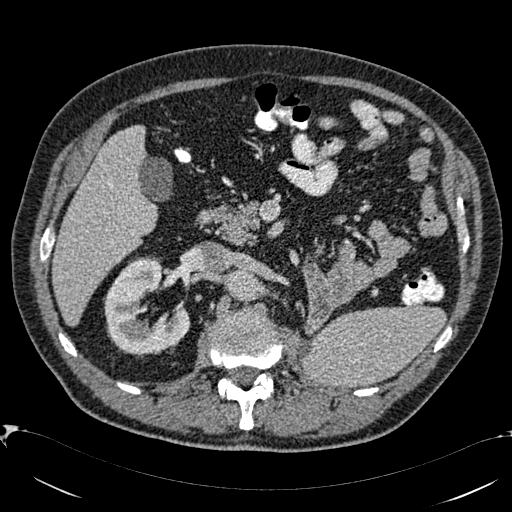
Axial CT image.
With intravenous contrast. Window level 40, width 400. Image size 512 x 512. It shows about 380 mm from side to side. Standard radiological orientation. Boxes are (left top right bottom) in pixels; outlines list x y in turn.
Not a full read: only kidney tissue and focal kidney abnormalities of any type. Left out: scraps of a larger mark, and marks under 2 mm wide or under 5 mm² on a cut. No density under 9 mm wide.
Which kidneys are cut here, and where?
Right kidney tissue: outline (141 259 158 261 160 266 162 267 162 276 160 277 158 286 148 291 141 299 141 305 146 307 146 311 137 316 136 322 142 326 154 327 163 319 169 321 178 313 178 311 181 310 186 311 190 319 189 329 178 342 178 344 174 346 169 346 162 352 127 352 126 350 121 349 112 340 109 334 108 319 106 318 105 311 105 299 106 295 108 294 109 288 112 286 113 282 124 268 126 268 133 261); the slice crosses its middle third. There is no left kidney.
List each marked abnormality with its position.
No focal abnormality is marked in the right kidney on this image.